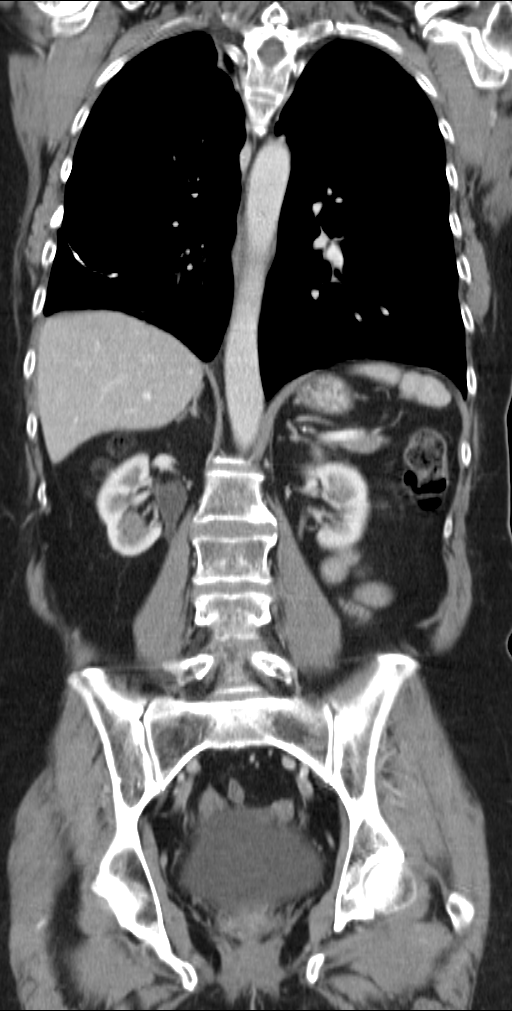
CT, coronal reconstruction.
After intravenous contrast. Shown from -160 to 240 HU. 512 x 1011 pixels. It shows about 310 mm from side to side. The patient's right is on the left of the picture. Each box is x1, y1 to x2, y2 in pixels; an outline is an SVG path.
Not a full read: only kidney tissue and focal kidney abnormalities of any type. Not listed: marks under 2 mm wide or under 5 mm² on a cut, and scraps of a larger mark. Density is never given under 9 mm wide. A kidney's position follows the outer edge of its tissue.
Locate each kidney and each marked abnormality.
The right renal parenchyma is at x1=97 y1=453 x2=163 y2=559. The left renal parenchyma is at x1=302 y1=461 x2=369 y2=550.
No focal abnormality is marked in either kidney on this image.